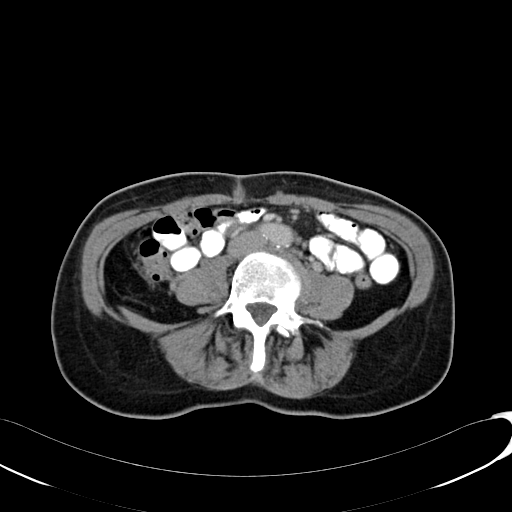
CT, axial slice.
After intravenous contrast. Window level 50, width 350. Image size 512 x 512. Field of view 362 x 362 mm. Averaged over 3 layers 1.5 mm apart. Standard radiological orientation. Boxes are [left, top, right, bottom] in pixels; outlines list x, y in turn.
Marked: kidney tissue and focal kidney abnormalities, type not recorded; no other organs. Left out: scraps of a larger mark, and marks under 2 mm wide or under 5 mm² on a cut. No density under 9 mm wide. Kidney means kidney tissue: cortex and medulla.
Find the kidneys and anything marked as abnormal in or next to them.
This slice is roughly 3 cm below the level of the kidneys and shows no kidney.